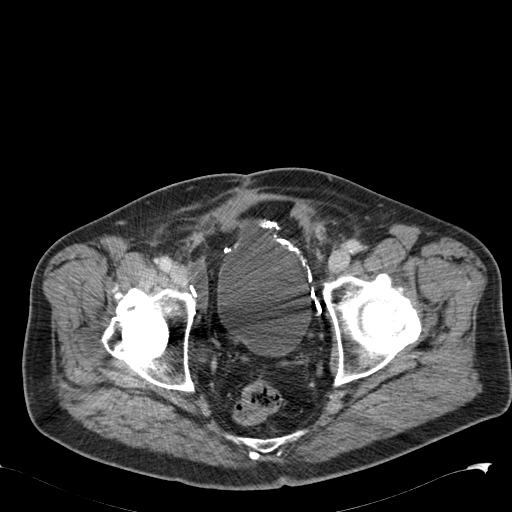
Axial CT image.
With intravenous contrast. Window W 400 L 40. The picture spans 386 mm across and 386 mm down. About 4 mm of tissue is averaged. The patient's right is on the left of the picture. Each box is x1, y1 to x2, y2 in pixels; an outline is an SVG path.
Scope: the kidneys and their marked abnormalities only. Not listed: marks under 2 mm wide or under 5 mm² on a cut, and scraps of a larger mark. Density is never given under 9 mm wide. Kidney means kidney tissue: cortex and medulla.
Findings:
The slice lies below the level of the kidney, by roughly 12 cm; no kidney tissue is cut.